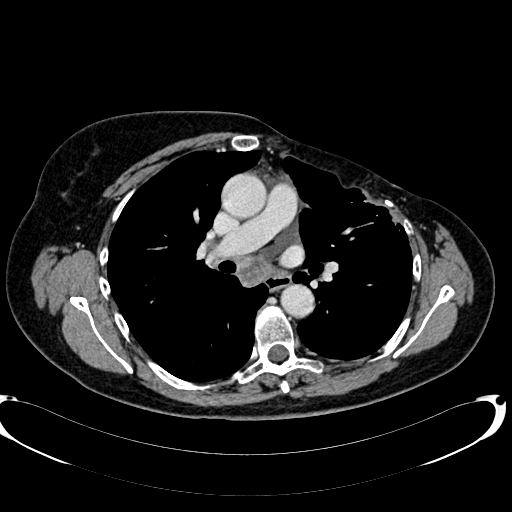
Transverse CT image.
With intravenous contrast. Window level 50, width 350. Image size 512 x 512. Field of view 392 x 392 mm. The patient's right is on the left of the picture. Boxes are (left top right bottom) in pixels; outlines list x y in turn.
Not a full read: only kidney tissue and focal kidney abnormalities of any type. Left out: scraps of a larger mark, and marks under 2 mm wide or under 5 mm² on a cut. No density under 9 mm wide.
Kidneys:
The slice lies above the level of the kidneys, by about 15 cm; no kidney tissue is cut.